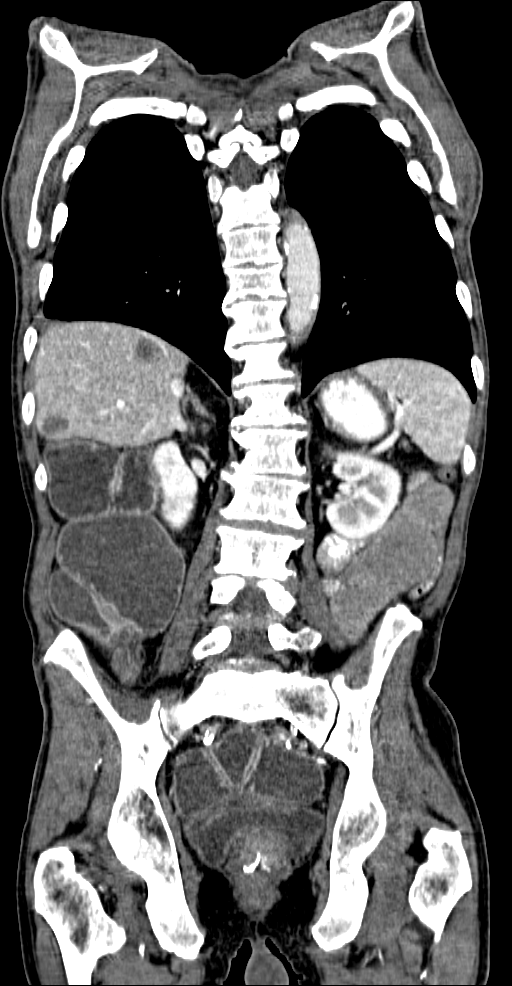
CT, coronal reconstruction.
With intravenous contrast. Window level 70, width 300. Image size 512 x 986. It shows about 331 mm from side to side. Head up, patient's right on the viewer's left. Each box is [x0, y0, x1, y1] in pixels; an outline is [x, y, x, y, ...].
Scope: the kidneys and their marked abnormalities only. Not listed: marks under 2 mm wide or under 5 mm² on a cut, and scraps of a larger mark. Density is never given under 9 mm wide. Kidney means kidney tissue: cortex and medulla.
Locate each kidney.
Right kidney tissue: [153, 441, 199, 499]. Left kidney tissue: [324, 450, 401, 540].
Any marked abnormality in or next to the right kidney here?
No. No focal abnormality is recorded in the right kidney on this cut.
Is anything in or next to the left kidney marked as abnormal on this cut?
No. The left kidney shows no marked focal abnormality here.